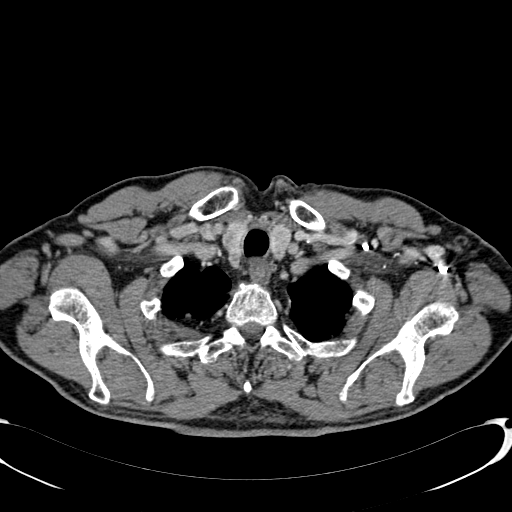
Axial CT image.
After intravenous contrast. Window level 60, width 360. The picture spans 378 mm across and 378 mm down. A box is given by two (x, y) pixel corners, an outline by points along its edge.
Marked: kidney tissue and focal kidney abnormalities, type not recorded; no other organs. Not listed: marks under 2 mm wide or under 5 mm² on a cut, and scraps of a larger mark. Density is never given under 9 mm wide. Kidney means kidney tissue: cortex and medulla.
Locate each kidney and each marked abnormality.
The slice lies above the level of the kidneys, by about 29 cm; no kidney tissue is cut.